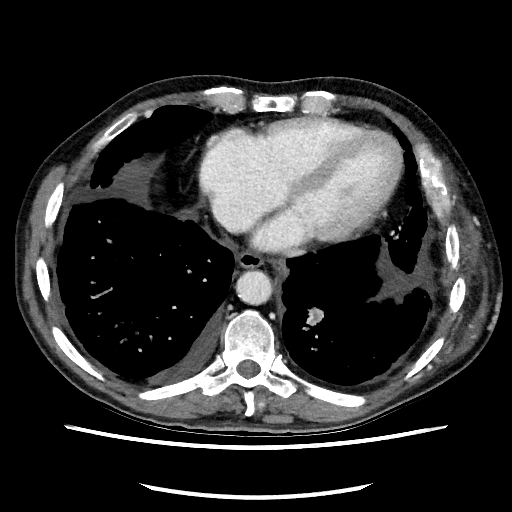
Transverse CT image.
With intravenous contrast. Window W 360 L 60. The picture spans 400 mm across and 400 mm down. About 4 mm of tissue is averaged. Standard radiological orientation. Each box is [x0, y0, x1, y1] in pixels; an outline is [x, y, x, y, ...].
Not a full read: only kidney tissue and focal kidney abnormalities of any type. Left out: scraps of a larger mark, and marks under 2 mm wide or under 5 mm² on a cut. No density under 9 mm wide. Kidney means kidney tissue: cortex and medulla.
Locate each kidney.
No kidney is on this slice, which lies about 6 cm above the level of the kidneys.
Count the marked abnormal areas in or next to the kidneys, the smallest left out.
None.